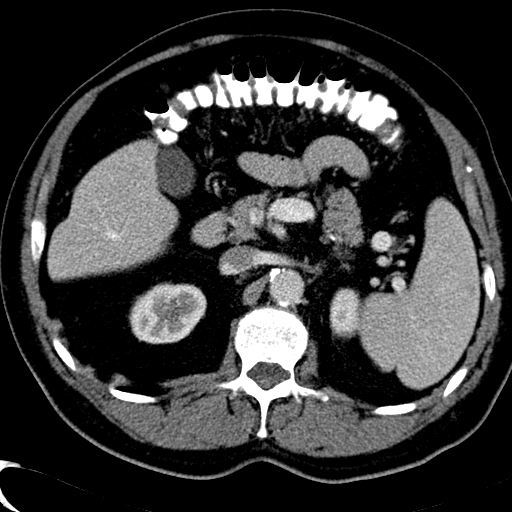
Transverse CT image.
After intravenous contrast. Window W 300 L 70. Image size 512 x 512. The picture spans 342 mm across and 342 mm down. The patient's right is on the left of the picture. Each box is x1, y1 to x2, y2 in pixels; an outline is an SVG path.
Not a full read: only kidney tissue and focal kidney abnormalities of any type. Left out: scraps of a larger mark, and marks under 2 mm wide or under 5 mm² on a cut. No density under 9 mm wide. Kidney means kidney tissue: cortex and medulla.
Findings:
Right kidney tissue: outline M159 284H187L188 286H195L197 289L201 290L204 293L205 298L207 299V310L205 311L204 316L186 337L181 338L175 343H147L146 341L139 340L136 337L135 333L133 332L132 320L130 319V316L132 315V310L135 306L136 301L141 296H143L148 290L158 286Z, at the level of its upper pole. Left kidney tissue: outline M343 289L353 290L358 295L359 299L358 314L356 315L355 321L356 329L355 334L352 335H338L336 332H334L331 326L332 299L334 298L335 293L338 290Z, at the level of its upper pole.
No focal abnormality is marked in either kidney on this image.